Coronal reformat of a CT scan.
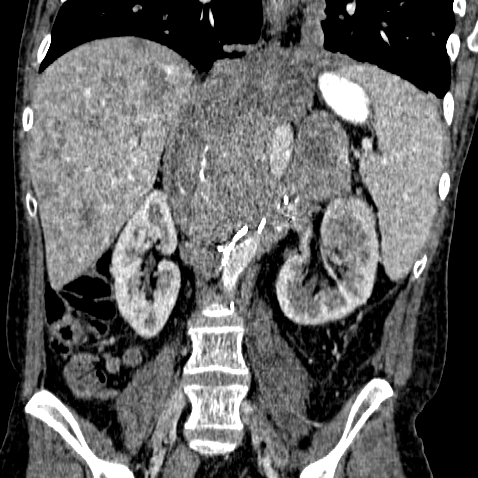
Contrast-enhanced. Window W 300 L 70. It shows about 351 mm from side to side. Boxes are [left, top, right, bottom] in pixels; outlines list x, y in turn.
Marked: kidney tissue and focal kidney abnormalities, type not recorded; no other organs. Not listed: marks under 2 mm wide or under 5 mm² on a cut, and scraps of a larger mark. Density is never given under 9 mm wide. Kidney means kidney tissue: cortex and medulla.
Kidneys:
Right kidney tissue: outline [152, 192, 161, 192, 164, 194, 167, 200, 170, 216, 176, 229, 175, 236, 177, 242, 175, 251, 172, 253, 164, 253, 163, 245, 157, 239, 155, 235, 156, 234, 154, 233, 146, 233, 144, 236, 145, 249, 143, 252, 143, 259, 141, 263, 142, 269, 145, 273, 141, 275, 140, 278, 148, 288, 154, 288, 157, 285, 158, 281, 158, 279, 153, 275, 157, 264, 162, 261, 172, 261, 180, 270, 181, 282, 180, 289, 177, 293, 175, 299, 176, 302, 172, 306, 173, 310, 170, 312, 171, 314, 167, 318, 167, 322, 153, 337, 142, 337, 126, 321, 118, 308, 118, 298, 114, 288, 115, 281, 112, 276, 112, 258, 114, 256, 113, 252, 115, 250, 115, 247, 121, 235, 124, 232, 124, 229, 128, 221, 138, 213, 139, 209, 142, 207, 144, 202]. Left kidney tissue: outline [340, 200, 361, 200, 369, 207, 373, 216, 371, 218, 373, 219, 373, 226, 376, 233, 375, 237, 379, 249, 377, 265, 375, 267, 374, 285, 371, 290, 371, 294, 366, 300, 366, 302, 362, 302, 359, 304, 345, 317, 336, 319, 334, 321, 330, 321, 328, 323, 324, 323, 322, 325, 300, 325, 292, 319, 290, 319, 281, 308, 277, 296, 277, 280, 279, 278, 285, 262, 292, 257, 306, 257, 310, 260, 310, 263, 303, 267, 304, 279, 302, 281, 302, 284, 304, 286, 308, 286, 311, 288, 314, 297, 316, 296, 323, 288, 335, 286, 337, 284, 337, 283, 327, 271, 327, 267, 333, 266, 337, 277, 340, 280, 342, 278, 343, 276, 338, 267, 334, 263, 332, 263, 336, 260, 336, 257, 339, 261, 345, 261, 346, 257, 344, 255, 340, 255, 337, 251, 326, 245, 324, 243, 323, 237, 323, 223, 326, 217, 326, 212, 330, 206].
No focal abnormality is marked in either kidney on this image.